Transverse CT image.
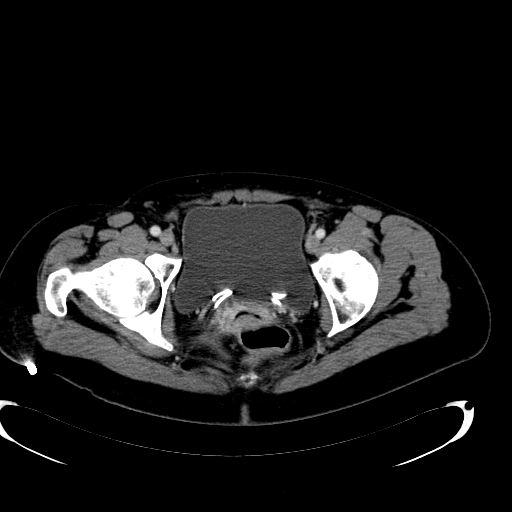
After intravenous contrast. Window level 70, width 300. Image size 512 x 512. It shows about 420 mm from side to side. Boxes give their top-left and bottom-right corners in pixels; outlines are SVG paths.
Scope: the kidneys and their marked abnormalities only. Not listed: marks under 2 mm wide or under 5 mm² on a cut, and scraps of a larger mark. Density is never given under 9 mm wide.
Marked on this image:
The slice lies below the level of the kidneys, by roughly 18 cm; no kidney tissue is cut.